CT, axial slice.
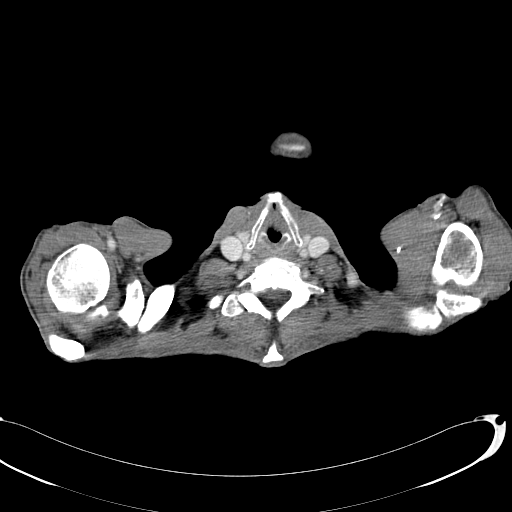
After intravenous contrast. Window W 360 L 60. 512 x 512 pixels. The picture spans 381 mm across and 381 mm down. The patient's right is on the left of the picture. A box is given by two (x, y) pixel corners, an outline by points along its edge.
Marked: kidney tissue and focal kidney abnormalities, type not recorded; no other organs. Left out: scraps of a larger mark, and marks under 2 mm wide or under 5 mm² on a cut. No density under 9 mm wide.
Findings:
This slice is roughly 34 cm above the level of the kidney and shows no kidney.